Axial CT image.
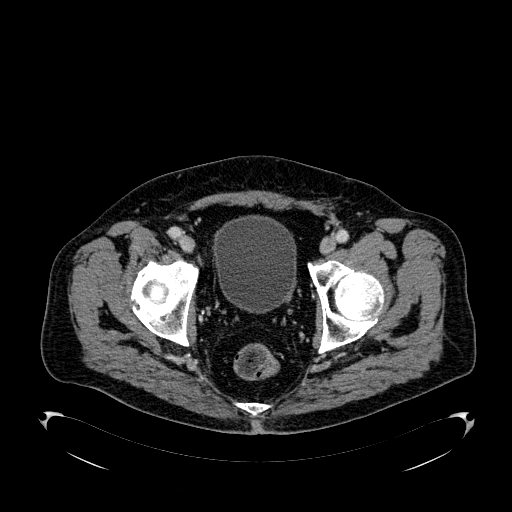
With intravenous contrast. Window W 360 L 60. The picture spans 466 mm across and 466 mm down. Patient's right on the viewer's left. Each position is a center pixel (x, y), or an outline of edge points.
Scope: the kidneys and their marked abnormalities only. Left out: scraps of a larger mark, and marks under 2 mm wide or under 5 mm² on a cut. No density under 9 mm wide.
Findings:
The slice lies below the level of the kidneys, by roughly 19 cm; no kidney tissue is cut.